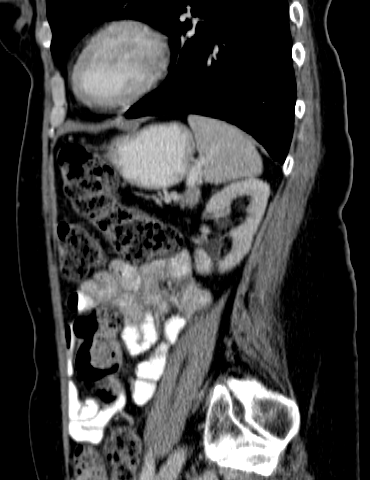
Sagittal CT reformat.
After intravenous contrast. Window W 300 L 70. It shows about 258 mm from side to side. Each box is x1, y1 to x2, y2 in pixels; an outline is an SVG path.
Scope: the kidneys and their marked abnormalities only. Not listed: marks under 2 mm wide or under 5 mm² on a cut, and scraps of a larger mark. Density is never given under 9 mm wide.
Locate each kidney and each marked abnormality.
Left kidney tissue: in two parts, outline M197 249L203 250L212 259L213 268L207 273L200 272L196 267L195 260L196 259V250Z and outline M254 177L261 179L265 183H267L270 188V195L268 197L265 212L263 214L260 225L255 232L249 251L235 267L225 272H221L218 268V264L232 248L231 233L239 224L243 222V219L246 214V209L249 204V200L245 196L239 197L232 203L229 211L223 214H207L206 205L215 192L219 191L224 187H227L231 183H236L240 180Z.
The left kidney shows no marked focal lesion here.